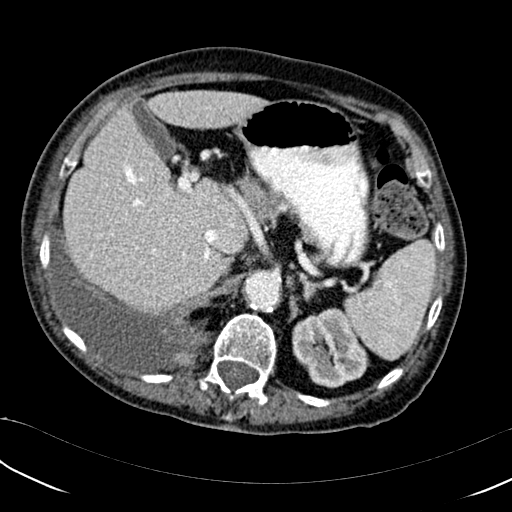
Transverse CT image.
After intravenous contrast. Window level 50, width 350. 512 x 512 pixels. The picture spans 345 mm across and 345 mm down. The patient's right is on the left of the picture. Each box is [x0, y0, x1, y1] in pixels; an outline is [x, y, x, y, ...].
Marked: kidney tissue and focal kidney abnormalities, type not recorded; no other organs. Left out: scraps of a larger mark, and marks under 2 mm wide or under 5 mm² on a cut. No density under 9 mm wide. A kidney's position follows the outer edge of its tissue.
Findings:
No right kidney on this image. The left renal parenchyma is at [290, 307, 370, 390], at the level of its upper third.